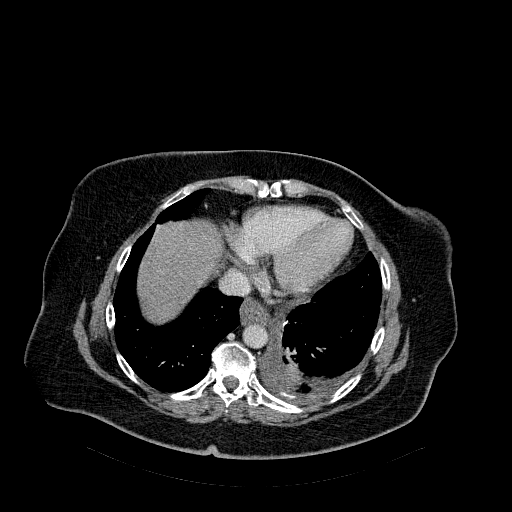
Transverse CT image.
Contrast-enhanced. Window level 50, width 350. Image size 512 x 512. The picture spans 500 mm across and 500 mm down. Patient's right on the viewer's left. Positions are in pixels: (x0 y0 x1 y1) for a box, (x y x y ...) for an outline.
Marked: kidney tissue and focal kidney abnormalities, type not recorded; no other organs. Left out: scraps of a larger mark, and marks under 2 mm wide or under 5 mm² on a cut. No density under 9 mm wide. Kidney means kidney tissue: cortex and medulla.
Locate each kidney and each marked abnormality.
This slice is about 8 cm above the level of the kidneys and shows no kidney.